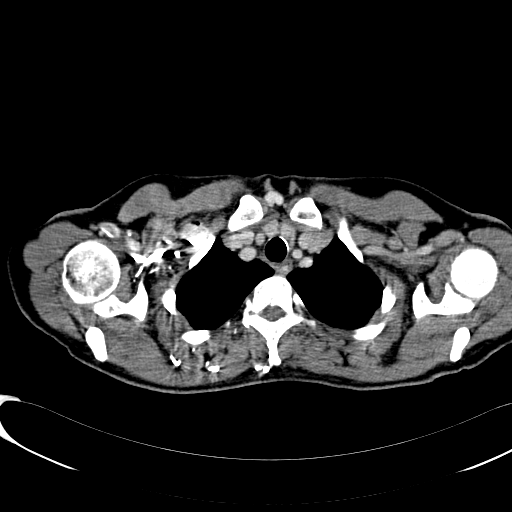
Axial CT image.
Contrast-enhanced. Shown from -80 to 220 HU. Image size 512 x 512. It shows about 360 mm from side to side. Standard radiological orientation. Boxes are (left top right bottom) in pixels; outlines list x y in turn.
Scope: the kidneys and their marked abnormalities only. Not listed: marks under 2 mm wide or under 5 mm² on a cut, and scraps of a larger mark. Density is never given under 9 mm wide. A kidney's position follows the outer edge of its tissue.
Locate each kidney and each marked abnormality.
This slice is roughly 23 cm above the level of the kidneys and shows no kidney.